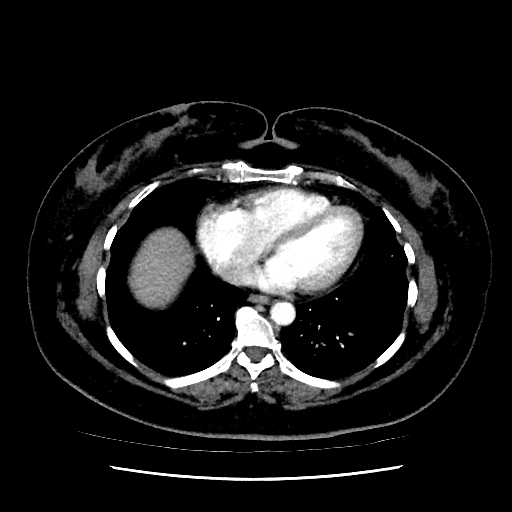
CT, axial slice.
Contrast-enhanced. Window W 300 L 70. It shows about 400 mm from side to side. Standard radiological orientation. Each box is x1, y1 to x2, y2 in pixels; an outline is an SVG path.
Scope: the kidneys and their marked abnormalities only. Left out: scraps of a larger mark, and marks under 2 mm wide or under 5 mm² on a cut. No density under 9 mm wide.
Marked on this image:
No kidney is on this slice, which lies roughly 8 cm above the level of the kidneys.